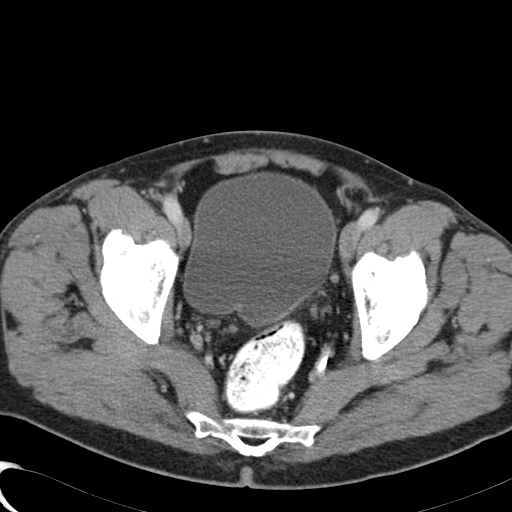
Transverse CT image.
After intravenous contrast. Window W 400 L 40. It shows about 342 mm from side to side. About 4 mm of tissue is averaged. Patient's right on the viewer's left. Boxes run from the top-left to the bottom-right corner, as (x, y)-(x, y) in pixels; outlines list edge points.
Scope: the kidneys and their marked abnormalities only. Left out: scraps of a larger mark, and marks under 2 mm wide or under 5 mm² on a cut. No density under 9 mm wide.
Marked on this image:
This slice is about 12 cm below the level of the kidneys and shows no kidney.